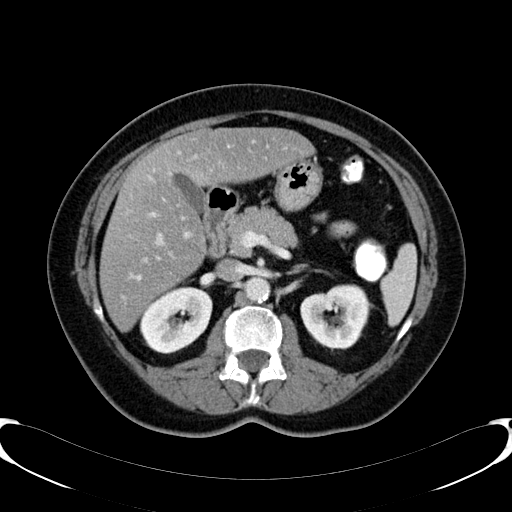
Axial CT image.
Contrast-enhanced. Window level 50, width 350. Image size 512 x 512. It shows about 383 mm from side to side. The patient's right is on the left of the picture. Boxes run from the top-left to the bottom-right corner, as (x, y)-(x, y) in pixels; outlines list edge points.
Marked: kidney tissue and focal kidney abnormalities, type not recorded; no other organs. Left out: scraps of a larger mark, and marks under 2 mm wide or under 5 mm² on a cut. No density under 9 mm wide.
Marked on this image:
Right kidney (139, 285)-(214, 355). Left kidney (298, 282)-(371, 350).
No focal abnormality is marked in either kidney on this image.